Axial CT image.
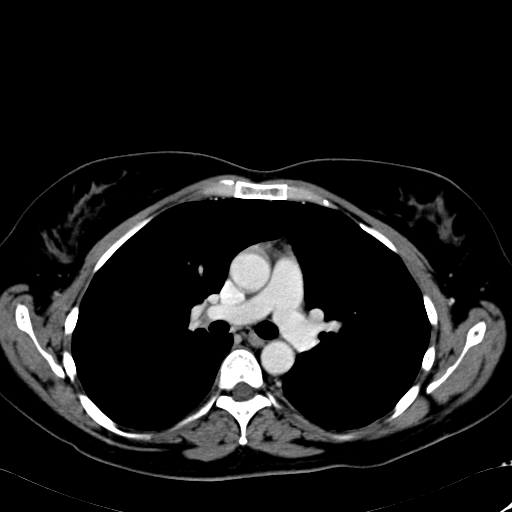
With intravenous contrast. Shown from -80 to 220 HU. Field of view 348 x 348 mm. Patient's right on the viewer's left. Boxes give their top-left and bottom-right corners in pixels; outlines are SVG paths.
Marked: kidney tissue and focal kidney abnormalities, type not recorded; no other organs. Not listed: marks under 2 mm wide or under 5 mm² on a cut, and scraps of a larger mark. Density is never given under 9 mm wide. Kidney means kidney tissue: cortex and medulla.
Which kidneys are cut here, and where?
No kidney is on this slice, which lies about 15 cm above the level of the kidneys.
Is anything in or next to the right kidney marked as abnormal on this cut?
No.
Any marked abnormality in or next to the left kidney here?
No.